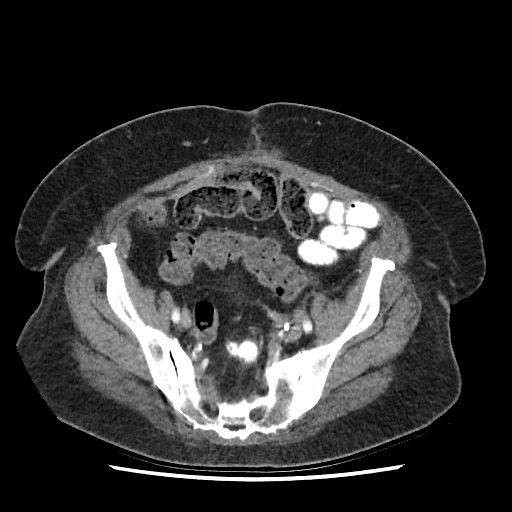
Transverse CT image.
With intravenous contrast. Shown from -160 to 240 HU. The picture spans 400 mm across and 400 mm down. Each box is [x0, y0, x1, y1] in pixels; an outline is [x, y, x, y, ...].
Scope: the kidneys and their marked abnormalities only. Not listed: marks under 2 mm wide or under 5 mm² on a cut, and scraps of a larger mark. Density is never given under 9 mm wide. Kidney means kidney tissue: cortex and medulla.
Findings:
This slice is about 8 cm below the level of the kidneys and shows no kidney.